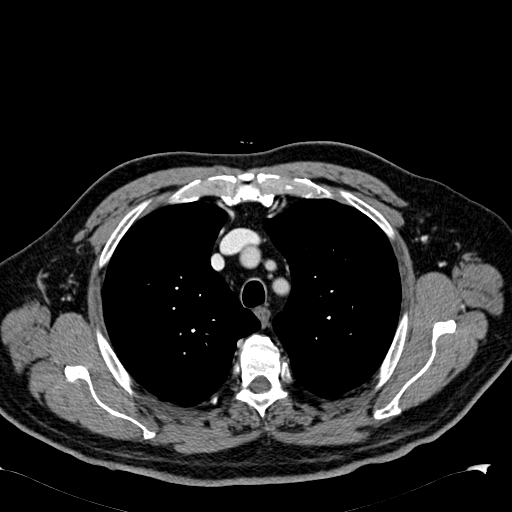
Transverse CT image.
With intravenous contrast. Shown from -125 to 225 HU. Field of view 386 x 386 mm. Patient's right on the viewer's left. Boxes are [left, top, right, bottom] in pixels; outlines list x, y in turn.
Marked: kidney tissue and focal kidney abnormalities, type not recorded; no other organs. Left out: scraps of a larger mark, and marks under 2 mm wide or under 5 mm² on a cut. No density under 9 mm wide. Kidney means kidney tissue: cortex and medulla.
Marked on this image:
The slice lies above the level of the kidney, by about 25 cm; no kidney tissue is cut.